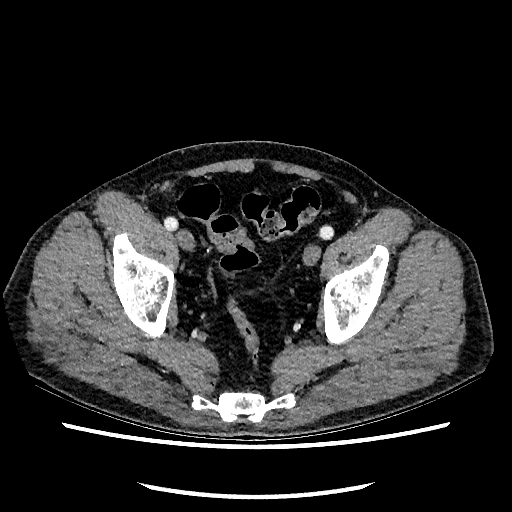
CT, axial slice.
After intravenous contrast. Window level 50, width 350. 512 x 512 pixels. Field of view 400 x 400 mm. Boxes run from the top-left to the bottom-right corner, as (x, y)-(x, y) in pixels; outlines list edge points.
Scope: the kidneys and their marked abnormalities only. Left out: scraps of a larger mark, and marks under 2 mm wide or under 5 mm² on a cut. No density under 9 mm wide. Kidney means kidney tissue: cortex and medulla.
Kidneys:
This slice is about 14 cm below the level of the kidneys and shows no kidney.